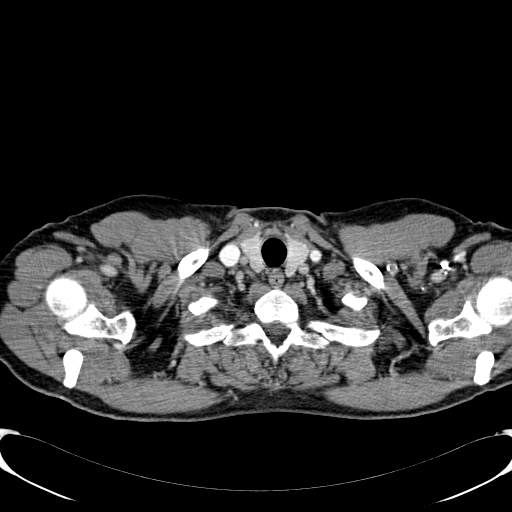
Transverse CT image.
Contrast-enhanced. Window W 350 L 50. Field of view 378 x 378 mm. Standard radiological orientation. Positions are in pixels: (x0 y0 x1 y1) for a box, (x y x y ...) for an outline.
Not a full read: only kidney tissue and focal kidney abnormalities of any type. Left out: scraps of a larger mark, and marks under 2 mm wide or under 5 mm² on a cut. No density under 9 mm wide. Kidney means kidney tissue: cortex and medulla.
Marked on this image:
The slice lies above the level of the kidney, by about 29 cm; no kidney tissue is cut.